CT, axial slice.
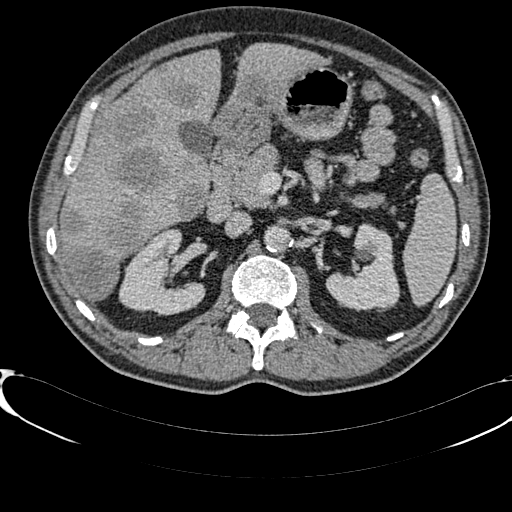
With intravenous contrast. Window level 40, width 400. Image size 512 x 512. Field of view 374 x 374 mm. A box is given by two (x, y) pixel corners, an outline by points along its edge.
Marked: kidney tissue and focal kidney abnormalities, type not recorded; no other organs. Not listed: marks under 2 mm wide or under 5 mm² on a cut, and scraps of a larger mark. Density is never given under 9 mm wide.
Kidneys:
The right renal parenchyma is at (117, 228)-(206, 316), at the level of its mid portion. Left kidney tissue: outline (362, 224) (368, 224) (370, 226) (375, 227) (376, 229) (385, 231) (392, 240) (394, 273) (396, 274) (400, 290) (398, 301) (392, 307) (368, 309) (367, 311) (357, 311) (356, 309) (345, 307) (344, 305) (338, 303) (331, 296) (329, 290) (327, 289) (326, 281) (327, 278) (331, 275) (340, 274) (343, 277) (356, 278) (359, 276) (364, 268) (371, 265) (372, 257) (368, 248) (363, 246) (355, 246) (356, 235) (359, 227); the slice crosses its mid portion.
- Area marked in the left renal sinus, at (355, 245)-(372, 260); lesion or part of the collecting system, not told apart; attenuation near 20 HU, darker than the nearby kidney tissue (about 110 HU).
No focal abnormality is marked in the right kidney on this image.